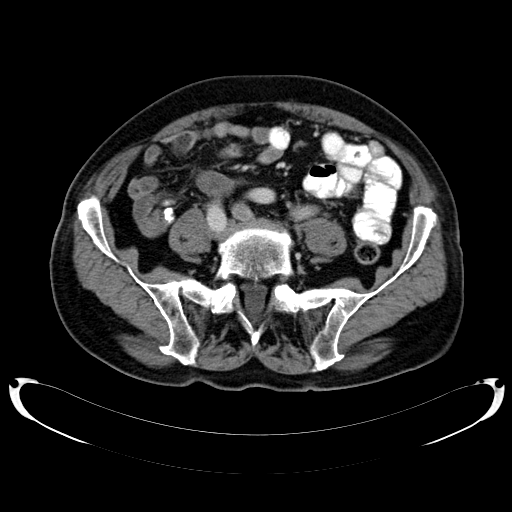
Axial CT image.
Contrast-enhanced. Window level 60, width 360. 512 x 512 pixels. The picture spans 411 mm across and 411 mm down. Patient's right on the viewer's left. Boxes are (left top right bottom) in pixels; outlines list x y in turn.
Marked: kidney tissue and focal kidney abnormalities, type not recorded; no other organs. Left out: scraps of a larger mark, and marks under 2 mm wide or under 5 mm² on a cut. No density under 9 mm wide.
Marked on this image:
The slice lies below the level of the kidneys, by roughly 4 cm; no kidney tissue is cut.